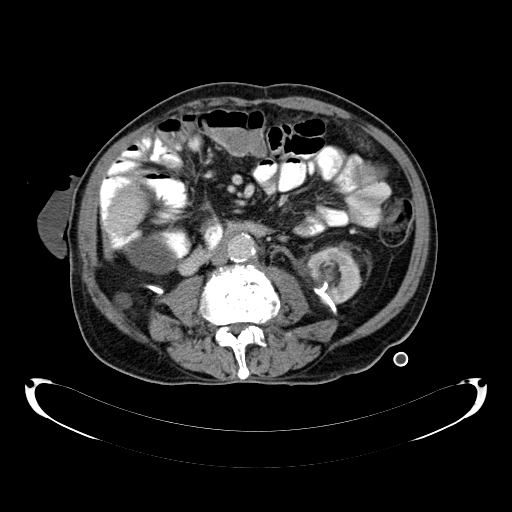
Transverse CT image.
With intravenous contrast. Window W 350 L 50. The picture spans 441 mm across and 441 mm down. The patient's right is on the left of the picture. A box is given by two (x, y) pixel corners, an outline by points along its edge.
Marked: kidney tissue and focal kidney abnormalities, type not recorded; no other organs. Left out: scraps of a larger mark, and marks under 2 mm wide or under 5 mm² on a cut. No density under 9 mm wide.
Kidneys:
On the right, this cut meets only the focal lesion; it joins the kidney tissue on other slices. Left kidney tissue: outline (332, 246) (338, 247) (338, 250) (342, 253) (350, 253) (355, 257) (359, 255) (355, 262) (358, 267) (361, 267) (361, 289) (348, 301) (336, 307) (325, 307) (319, 299) (319, 293) (324, 288) (333, 290) (339, 285) (340, 272) (336, 264) (324, 265) (320, 271) (320, 278) (313, 279) (311, 275) (312, 272) (308, 268) (308, 259) (309, 256) (313, 253) (324, 247).
18 x 15 mm focal lesion of the right kidney, at (112, 291)-(134, 310). 47 x 34 mm focal lesion of the right kidney, outline (150, 233) (157, 233) (166, 237) (171, 248) (177, 255) (176, 264) (172, 272) (169, 274) (163, 275) (138, 268) (129, 262) (125, 257) (125, 252) (123, 250) (125, 245) (133, 241) (137, 237) (146, 237); average density 15 HU. Focal lesion of the left kidney, medial part, 15 x 10 mm, at (297, 258)-(312, 277); attenuation near 15 HU, close to water in density, hypodense to the adjacent parenchyma (90 HU). Focal lesion of the left kidney, at (337, 241)-(353, 255); seen only at its margin on this cut.